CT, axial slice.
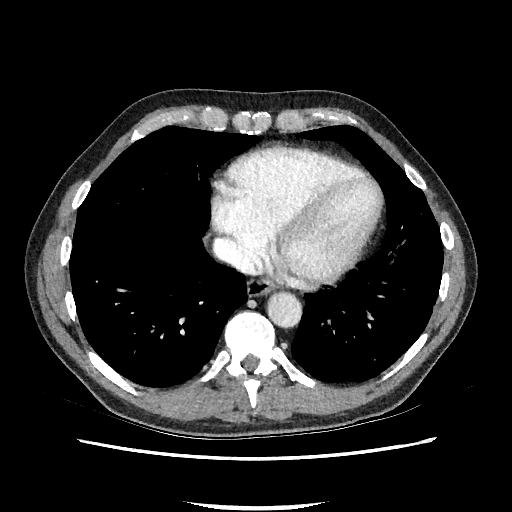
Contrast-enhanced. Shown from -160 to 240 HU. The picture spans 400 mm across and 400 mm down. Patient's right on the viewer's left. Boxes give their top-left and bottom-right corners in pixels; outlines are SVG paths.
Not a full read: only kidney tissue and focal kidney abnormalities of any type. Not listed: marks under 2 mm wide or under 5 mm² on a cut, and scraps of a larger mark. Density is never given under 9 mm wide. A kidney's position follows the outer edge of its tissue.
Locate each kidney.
The slice lies above the level of the kidneys, by about 7 cm; no kidney tissue is cut.
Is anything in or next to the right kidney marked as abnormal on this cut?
No.
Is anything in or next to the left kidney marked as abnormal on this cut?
No.